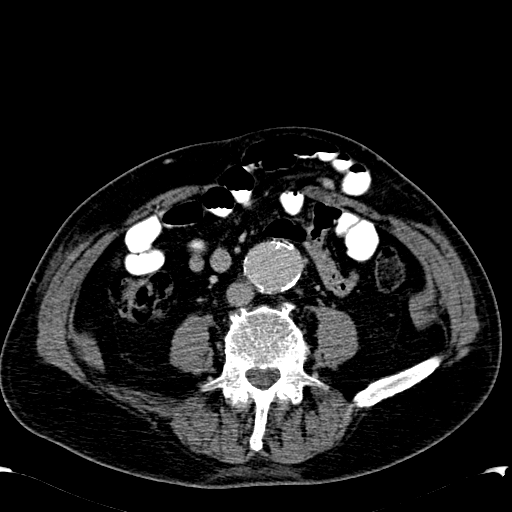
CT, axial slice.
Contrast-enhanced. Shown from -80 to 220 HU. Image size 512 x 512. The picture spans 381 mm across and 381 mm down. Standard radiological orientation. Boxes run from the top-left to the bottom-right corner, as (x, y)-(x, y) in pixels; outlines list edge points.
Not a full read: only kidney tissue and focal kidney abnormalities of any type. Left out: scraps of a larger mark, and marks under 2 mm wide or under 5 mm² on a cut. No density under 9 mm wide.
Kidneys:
No kidney is on this slice, which lies less than 3 cm below the level of the kidneys.